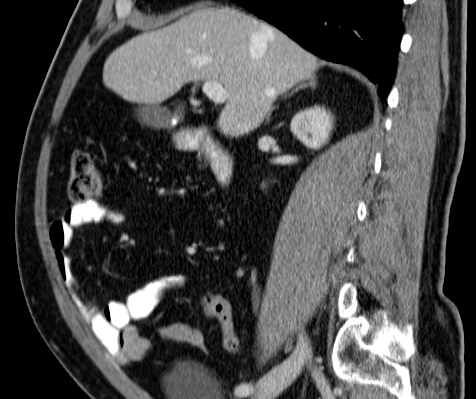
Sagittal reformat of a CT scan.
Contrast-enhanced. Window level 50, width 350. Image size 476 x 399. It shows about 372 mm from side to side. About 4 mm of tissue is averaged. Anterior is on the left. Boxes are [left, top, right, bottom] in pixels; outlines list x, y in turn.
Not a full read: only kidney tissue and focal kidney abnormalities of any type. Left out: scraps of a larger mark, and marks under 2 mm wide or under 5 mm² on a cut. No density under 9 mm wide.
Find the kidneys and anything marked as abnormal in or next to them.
Right kidney tissue: [290, 104, 335, 151].
[{"finding": "focal abnormality", "kidney": "right", "notes": "under 5 mm on this cut", "location": "[306, 132, 313, 139]"}]